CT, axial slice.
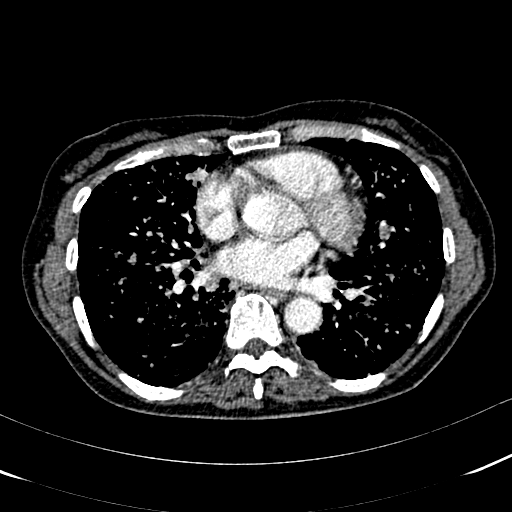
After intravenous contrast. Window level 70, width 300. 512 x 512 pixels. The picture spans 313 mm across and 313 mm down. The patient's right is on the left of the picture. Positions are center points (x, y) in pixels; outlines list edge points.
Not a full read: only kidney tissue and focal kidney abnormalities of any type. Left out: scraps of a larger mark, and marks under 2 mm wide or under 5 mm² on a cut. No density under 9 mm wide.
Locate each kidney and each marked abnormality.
The slice lies above the level of the kidneys, by about 9 cm; no kidney tissue is cut.